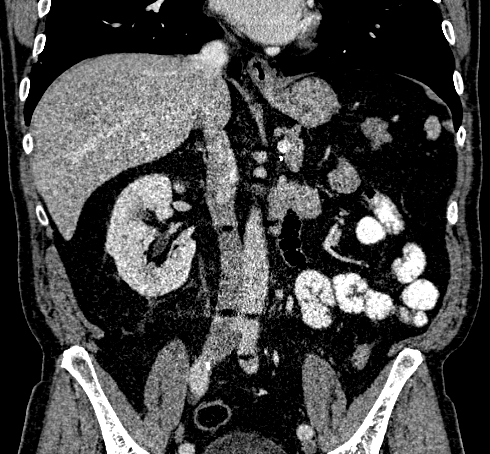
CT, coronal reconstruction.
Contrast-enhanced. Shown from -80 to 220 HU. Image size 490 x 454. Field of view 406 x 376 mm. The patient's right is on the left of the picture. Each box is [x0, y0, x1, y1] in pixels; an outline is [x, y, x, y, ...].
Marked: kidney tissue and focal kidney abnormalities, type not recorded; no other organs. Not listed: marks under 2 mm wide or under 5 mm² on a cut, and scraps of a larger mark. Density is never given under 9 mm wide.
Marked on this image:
Right kidney tissue: outline [148, 173, 163, 174, 169, 180, 171, 185, 171, 202, 174, 213, 169, 217, 162, 217, 158, 216, 152, 210, 149, 211, 144, 218, 143, 224, 156, 230, 155, 235, 149, 238, 141, 238, 138, 243, 146, 246, 147, 254, 152, 262, 165, 262, 172, 251, 176, 249, 178, 246, 181, 246, 187, 239, 192, 239, 196, 244, 186, 280, 173, 291, 161, 296, 145, 296, 135, 291, 123, 278, 113, 256, 106, 248, 109, 227, 118, 199, 132, 183]. The left kidney is absent.